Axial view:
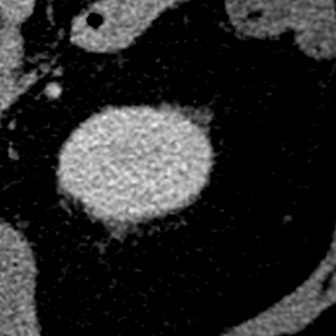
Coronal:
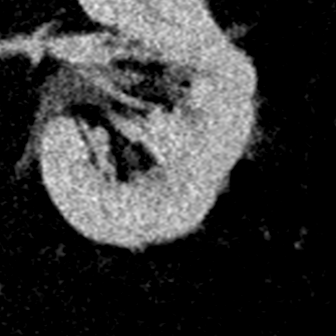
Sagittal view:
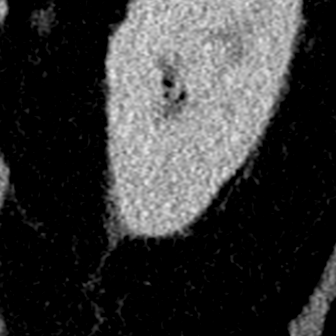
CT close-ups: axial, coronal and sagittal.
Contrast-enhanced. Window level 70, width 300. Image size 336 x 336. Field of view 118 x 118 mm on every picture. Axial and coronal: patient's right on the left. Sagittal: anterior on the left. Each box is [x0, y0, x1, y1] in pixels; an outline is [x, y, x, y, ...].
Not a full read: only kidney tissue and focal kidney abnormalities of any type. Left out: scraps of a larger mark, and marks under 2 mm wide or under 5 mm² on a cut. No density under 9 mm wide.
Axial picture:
Left kidney tissue: outline [123, 106, 166, 106, 169, 108, 177, 108, 199, 125, 202, 132, 210, 142, 214, 163, 211, 175, 204, 187, 186, 205, 164, 213, 155, 213, 141, 218, 105, 218, 79, 203, 60, 187, 54, 172, 55, 160, 58, 156, 61, 145, 71, 133, 72, 129, 80, 121, 83, 121, 92, 114, 99, 113, 106, 108, 120, 108], cut through its lower third.
The left kidney shows no marked lesion here.
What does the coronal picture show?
Left kidney tissue: outline [77, 0, 204, 0, 210, 7, 224, 34, 233, 43, 244, 49, 252, 58, 256, 67, 258, 80, 253, 95, 253, 129, 248, 141, 248, 149, 224, 178, 223, 180, 227, 186, 221, 197, 215, 202, 214, 207, 205, 220, 199, 224, 197, 232, 188, 235, 180, 235, 166, 241, 146, 246, 110, 246, 75, 233, 73, 228, 61, 218, 53, 207, 44, 188, 43, 173, 40, 167, 41, 143, 43, 140, 44, 129, 47, 125, 61, 118, 74, 121, 81, 128, 81, 136, 86, 143, 92, 158, 103, 170, 103, 174, 112, 179, 125, 179, 134, 173, 143, 172, 153, 165, 155, 161, 143, 147, 135, 141, 124, 137, 116, 126, 122, 123, 138, 123, 150, 114, 169, 113, 179, 99, 178, 96, 169, 87, 165, 80, 165, 68, 162, 65, 154, 60, 135, 60, 129, 58, 131, 44, 128, 41, 117, 41, 114, 35, 97, 22, 83, 7, 79, 5] (cut off by the picture's edge).
No lesion is recorded in the left kidney on this cut.
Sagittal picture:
Left kidney tissue: outline [130, 0, 303, 0, 300, 31, 292, 51, 292, 58, 287, 77, 282, 85, 273, 117, 263, 131, 243, 167, 226, 183, 220, 195, 212, 200, 204, 208, 204, 211, 193, 219, 186, 227, 185, 231, 174, 235, 145, 238, 137, 237, 122, 226, 113, 209, 110, 172, 108, 167, 110, 143, 106, 134, 106, 120, 108, 117, 106, 56, 111, 42, 126, 23, 126, 7] (partly outside the picture).
The left kidney shows no marked lesion here.